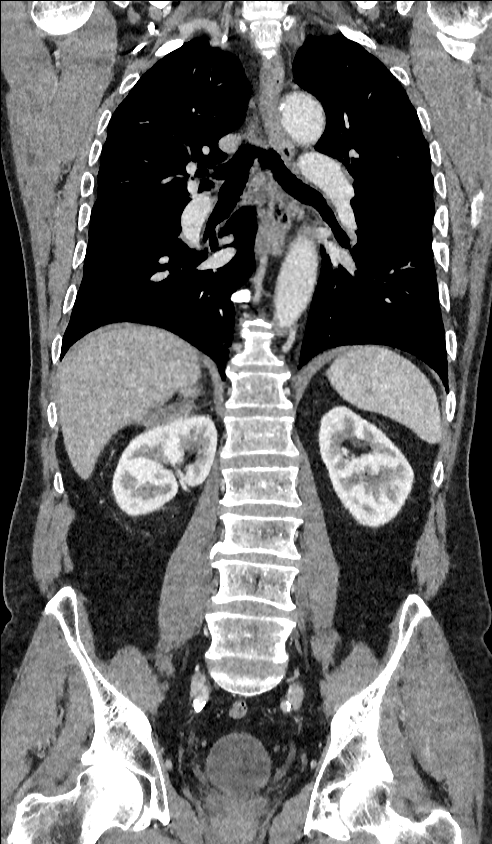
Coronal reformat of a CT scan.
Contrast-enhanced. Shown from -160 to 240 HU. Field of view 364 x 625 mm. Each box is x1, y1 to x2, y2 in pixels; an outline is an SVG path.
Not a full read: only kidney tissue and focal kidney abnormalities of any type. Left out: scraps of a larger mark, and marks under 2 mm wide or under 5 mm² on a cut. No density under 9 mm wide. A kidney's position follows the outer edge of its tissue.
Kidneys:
Right kidney tissue: outline M190 416L208 417L216 430L215 458L208 476L200 486L182 485L180 482V476L186 471L187 467L197 457V456L190 450H186L181 455L182 458L178 462H173L163 458L159 461L160 464L173 472L176 476L177 492L174 497L161 509L146 515L131 516L123 512V510L119 507L113 496L112 485L113 476L127 446L137 436L154 427L176 422Z. The left renal parenchyma is at x1=317 y1=403 x2=415 y2=531.
[{"finding": "mass next to the right kidney", "size": "51 by 19 mm", "density": "average density 50 HU, lower than the kidney tissue beside it (about 185 HU)", "notes": "probably adrenal", "location": "outline M190 389L196 390L195 395L190 399L195 404V408L191 412L185 414L178 421L156 427H146L135 423L134 421L135 418L143 412L161 409L166 405L178 404L180 401H183L185 399L181 395L180 390Z"}]
No focal abnormality is marked in the left kidney on this image.